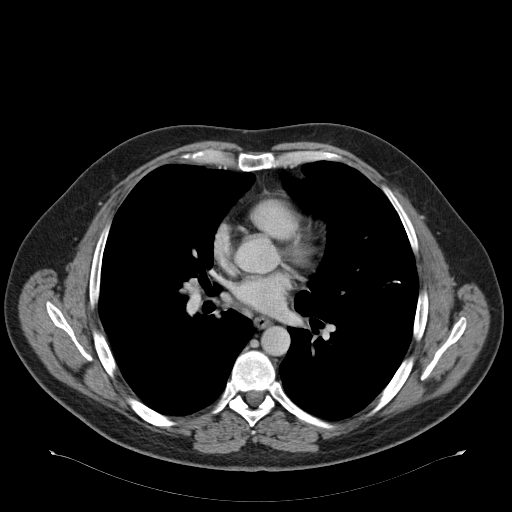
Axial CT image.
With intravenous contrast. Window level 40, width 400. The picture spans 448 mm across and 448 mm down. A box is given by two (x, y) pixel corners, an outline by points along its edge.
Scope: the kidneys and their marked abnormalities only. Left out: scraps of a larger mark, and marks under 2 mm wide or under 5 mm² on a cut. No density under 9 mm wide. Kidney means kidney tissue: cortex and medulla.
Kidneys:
This slice is roughly 13 cm above the level of the kidneys and shows no kidney.